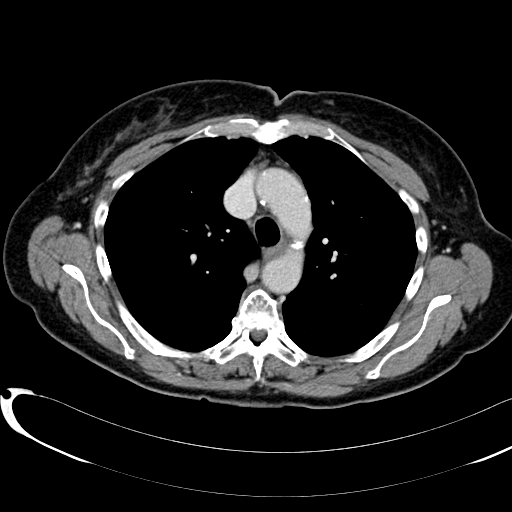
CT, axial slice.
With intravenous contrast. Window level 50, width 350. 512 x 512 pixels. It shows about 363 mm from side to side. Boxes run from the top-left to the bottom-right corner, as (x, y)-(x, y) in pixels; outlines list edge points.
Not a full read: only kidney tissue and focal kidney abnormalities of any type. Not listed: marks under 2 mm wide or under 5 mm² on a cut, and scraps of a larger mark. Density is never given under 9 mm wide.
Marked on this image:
The slice lies above the level of the kidneys, by about 18 cm; no kidney tissue is cut.